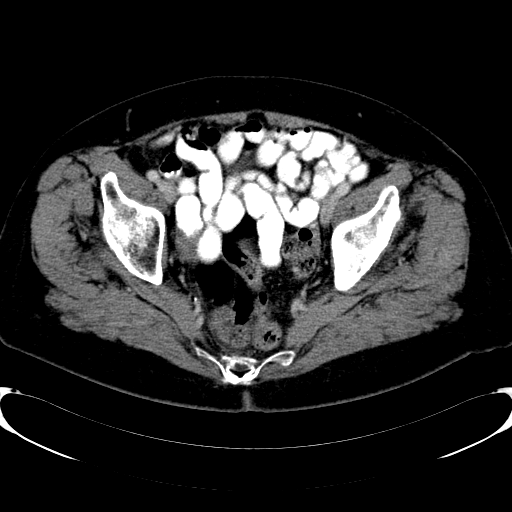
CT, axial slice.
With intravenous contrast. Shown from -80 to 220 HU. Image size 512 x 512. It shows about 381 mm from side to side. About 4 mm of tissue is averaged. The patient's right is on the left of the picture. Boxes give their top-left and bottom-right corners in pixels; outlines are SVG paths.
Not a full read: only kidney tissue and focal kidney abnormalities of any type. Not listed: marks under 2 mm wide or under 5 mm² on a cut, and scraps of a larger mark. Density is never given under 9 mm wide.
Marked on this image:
This slice is about 10 cm below the level of the kidneys and shows no kidney.